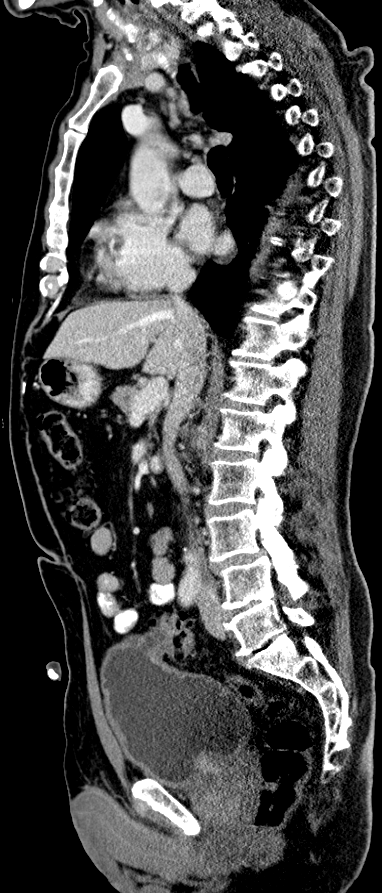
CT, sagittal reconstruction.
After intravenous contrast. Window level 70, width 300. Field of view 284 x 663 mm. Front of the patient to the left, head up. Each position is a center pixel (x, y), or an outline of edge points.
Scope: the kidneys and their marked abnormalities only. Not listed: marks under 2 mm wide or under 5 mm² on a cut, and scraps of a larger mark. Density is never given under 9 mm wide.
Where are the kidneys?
Right kidney tissue: outline (194, 426) (201, 426) (205, 436) (209, 441) (209, 445) (203, 446) (198, 449) (190, 449) (186, 446) (186, 442) (190, 436), as outlined; it is close to the midline and possibly not kidney.
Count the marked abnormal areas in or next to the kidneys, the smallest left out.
None.
No focal abnormality is recorded in the right kidney on this cut.